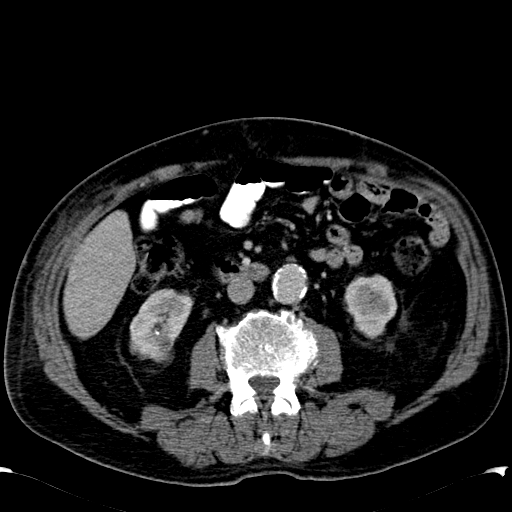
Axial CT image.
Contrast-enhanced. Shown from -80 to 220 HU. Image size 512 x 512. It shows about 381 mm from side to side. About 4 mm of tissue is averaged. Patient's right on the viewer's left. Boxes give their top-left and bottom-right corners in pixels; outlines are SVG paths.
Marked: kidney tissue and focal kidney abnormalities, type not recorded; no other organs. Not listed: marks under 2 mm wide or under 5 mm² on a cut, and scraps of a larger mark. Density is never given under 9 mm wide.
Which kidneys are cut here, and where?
Right kidney tissue: outline M161 289H172L181 294L189 295L192 301V308L180 333L176 340L174 341L173 347L169 349L163 356L162 362L160 364L152 358L141 356L134 351L131 345L130 325L140 306L153 293Z; the slice crosses its lower third. Left kidney x1=342 y1=272 x2=399 y2=341, cut through its lower third.
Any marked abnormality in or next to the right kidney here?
Yes. Right renal focal abnormality, at x1=161 y1=348 x2=175 y2=365; seen only at its margin on this cut.
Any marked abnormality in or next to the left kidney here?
Yes. Focal abnormality of the left kidney, at x1=376 y1=334 x2=384 y2=342; seen only at its margin on this cut.